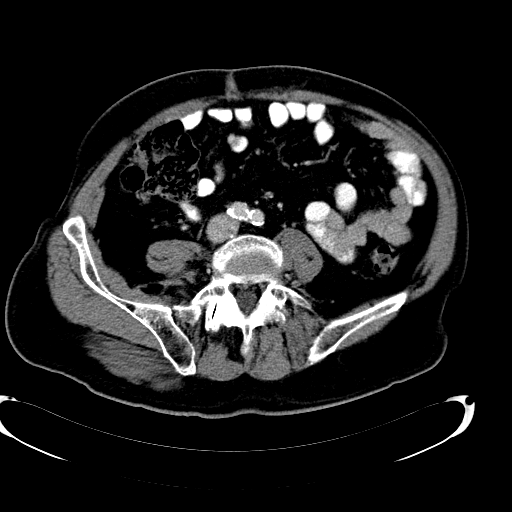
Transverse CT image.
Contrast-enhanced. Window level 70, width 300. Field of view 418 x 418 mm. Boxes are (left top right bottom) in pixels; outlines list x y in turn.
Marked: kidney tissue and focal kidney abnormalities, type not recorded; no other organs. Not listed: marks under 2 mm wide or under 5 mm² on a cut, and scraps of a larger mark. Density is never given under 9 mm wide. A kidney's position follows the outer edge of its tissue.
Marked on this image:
This slice is roughly 4 cm below the level of the kidneys and shows no kidney.